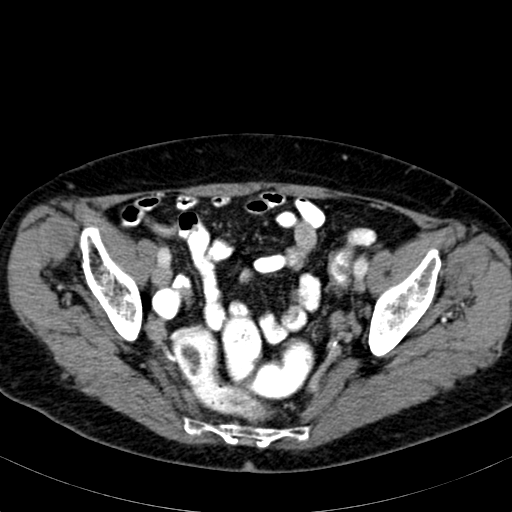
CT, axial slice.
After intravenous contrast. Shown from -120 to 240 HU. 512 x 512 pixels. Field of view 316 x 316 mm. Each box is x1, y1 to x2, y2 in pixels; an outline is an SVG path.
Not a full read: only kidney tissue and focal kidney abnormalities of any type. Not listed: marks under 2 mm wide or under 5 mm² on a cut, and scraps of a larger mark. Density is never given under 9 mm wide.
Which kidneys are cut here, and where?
This slice is roughly 13 cm below the level of the kidneys and shows no kidney.
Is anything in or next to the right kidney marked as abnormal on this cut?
No.
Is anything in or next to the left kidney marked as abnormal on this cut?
No.